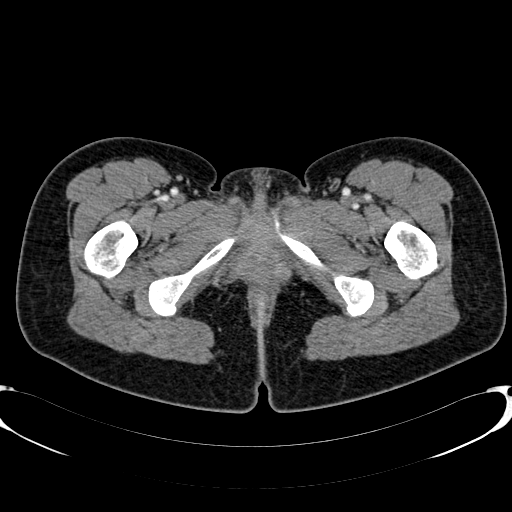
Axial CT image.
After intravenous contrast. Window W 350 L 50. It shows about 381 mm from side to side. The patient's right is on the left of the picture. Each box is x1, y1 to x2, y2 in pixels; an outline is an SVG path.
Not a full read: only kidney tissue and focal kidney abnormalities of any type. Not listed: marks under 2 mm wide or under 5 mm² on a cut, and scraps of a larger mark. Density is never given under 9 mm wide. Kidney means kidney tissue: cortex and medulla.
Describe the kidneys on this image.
This slice is roughly 20 cm below the level of the kidneys and shows no kidney.